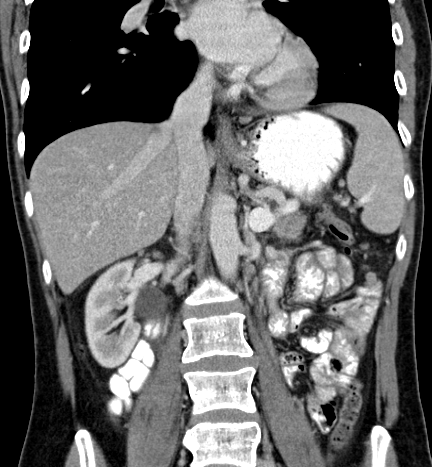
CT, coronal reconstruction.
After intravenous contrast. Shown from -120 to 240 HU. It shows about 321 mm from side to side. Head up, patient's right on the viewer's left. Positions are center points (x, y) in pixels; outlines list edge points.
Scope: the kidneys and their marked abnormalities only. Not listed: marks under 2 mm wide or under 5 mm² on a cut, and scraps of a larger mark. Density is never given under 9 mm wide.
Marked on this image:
Right kidney tissue: outline (128, 259) (133, 260) (133, 268) (130, 275) (130, 280) (121, 293) (120, 302) (116, 304) (113, 310) (114, 319) (119, 322) (117, 326) (113, 328) (112, 331) (117, 332) (121, 329) (127, 320) (135, 320) (140, 324) (140, 335) (125, 360) (118, 366) (108, 368) (101, 365) (95, 359) (89, 346) (86, 333) (86, 299) (90, 289) (101, 274) (104, 273) (114, 264). No left kidney on this image.
No focal abnormality is marked in the right kidney on this image.